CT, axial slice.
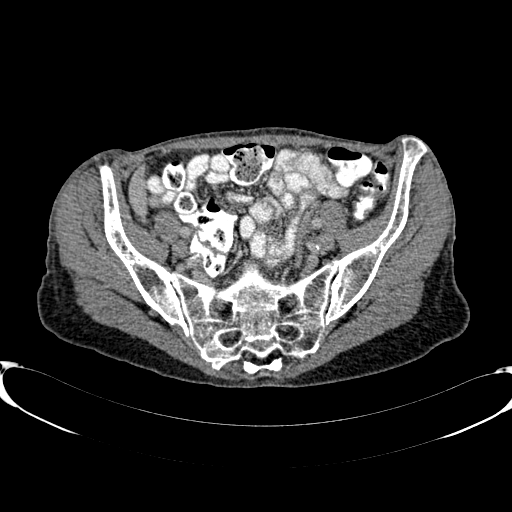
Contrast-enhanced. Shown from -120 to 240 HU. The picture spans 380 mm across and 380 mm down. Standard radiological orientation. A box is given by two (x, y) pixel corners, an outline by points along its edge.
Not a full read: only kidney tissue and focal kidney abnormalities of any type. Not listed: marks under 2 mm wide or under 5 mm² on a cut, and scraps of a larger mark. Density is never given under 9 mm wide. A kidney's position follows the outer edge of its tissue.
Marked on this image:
No kidney is on this slice, which lies about 7 cm below the level of the kidneys.